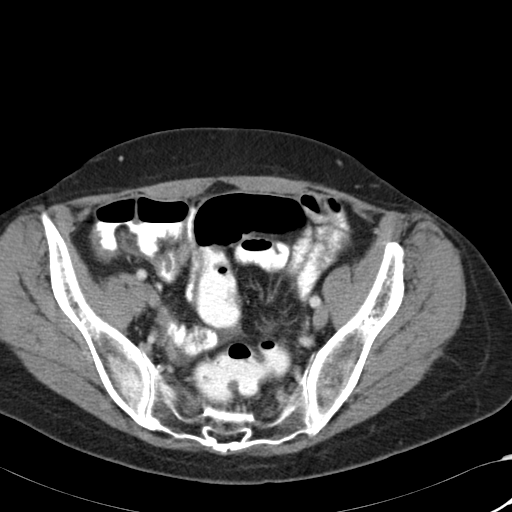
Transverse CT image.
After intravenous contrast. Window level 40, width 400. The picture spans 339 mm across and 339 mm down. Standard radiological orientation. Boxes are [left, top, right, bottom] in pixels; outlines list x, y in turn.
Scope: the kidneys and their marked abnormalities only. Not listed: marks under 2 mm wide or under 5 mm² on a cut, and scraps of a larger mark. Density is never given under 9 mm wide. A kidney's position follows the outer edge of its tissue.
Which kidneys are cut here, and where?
This slice is roughly 11 cm below the level of the kidney and shows no kidney.
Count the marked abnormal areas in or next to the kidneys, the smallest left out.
None.